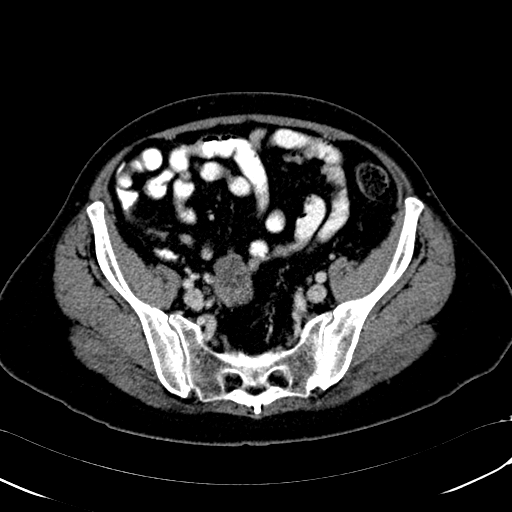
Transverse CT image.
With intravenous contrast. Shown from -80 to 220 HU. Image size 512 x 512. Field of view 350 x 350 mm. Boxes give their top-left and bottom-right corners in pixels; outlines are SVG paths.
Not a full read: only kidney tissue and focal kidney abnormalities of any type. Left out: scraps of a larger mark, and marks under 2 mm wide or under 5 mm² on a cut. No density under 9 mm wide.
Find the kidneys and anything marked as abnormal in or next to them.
No kidney is on this slice, which lies about 8 cm below the level of the kidneys.